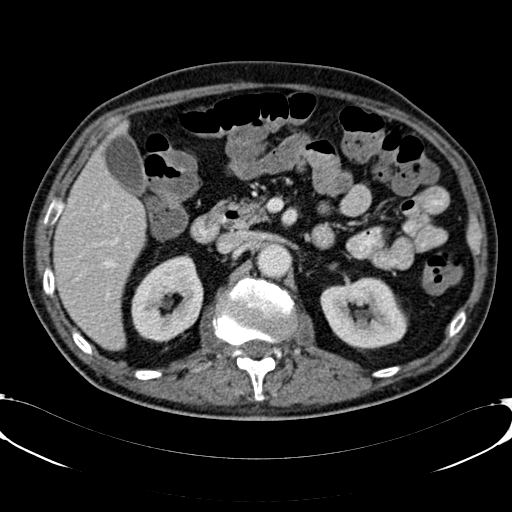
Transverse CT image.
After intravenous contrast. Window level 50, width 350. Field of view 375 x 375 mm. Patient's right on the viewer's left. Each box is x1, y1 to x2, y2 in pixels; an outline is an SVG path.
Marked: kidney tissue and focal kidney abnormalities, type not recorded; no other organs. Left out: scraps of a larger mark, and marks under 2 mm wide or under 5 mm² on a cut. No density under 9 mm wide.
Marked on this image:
Right kidney tissue: outline M180 256L189 257L195 264L197 275L203 287V300L200 315L197 321L192 326L173 339L169 341L149 340L139 334L133 324L132 300L134 294L141 282L152 270L163 263Z. Left kidney tissue: outline M364 277H373L381 280L389 287L395 297L397 304L405 317L407 325L406 332L399 341L382 347L372 349H360L353 347L343 340H341L331 329L322 309L321 295L331 287L352 284L357 279Z.
No focal abnormality is marked in either kidney on this image.